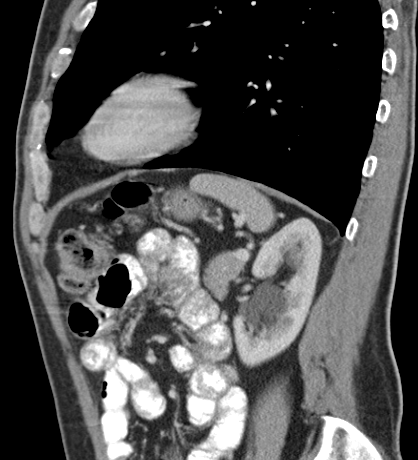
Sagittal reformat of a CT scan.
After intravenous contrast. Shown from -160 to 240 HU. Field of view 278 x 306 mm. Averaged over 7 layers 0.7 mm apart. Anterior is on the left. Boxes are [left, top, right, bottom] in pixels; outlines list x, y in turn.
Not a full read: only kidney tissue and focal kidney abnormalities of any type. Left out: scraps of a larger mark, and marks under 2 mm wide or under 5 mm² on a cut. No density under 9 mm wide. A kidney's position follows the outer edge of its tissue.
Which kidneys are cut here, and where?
Left kidney tissue: outline [299, 217, 308, 218, 317, 228, 321, 238, 321, 257, 317, 273, 315, 292, 308, 313, 299, 333, 290, 345, 279, 354, 261, 364, 252, 367, 247, 366, 242, 362, 235, 342, 233, 324, 236, 317, 241, 315, 246, 318, 245, 322, 248, 325, 258, 325, 258, 335, 263, 331, 272, 322, 266, 313, 269, 309, 269, 303, 271, 299, 276, 293, 283, 288, 284, 285, 293, 276, 296, 269, 296, 262, 291, 257, 286, 255, 283, 257, 278, 268, 273, 274, 267, 277, 257, 277, 253, 273, 254, 262, 263, 243, 284, 226].
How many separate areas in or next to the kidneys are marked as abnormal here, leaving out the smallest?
None to list on this cut.